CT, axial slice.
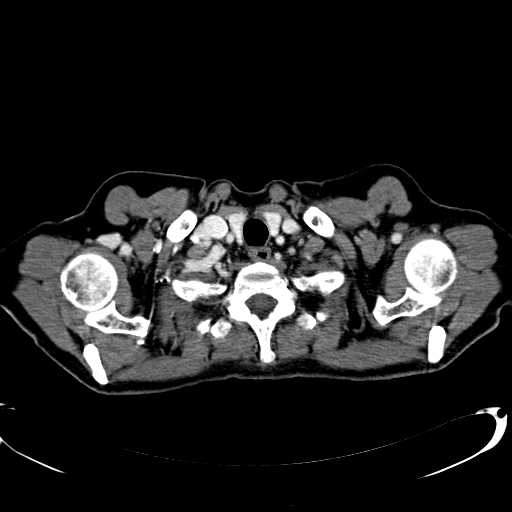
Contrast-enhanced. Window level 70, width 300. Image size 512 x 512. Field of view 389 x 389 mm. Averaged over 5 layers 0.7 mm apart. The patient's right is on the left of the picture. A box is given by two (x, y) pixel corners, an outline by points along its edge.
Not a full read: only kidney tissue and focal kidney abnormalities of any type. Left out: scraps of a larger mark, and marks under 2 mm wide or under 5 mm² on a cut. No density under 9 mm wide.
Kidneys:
No kidney is on this slice, which lies roughly 27 cm above the level of the kidney.